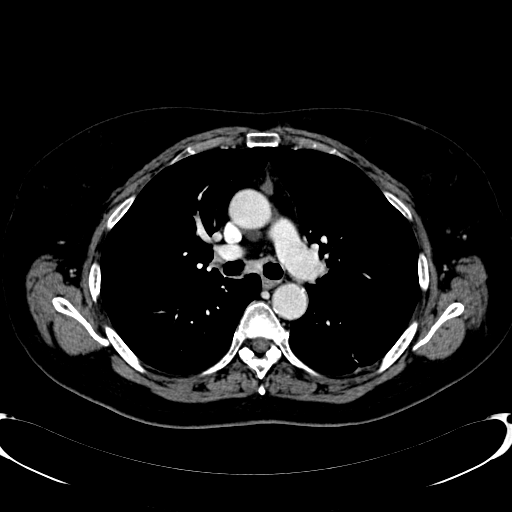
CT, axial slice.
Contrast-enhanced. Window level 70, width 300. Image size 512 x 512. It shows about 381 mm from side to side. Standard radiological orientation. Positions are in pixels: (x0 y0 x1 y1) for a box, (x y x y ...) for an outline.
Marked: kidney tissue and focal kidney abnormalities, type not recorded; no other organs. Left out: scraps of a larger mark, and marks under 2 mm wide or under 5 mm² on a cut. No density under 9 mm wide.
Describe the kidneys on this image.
This slice is roughly 16 cm above the level of the kidney and shows no kidney.